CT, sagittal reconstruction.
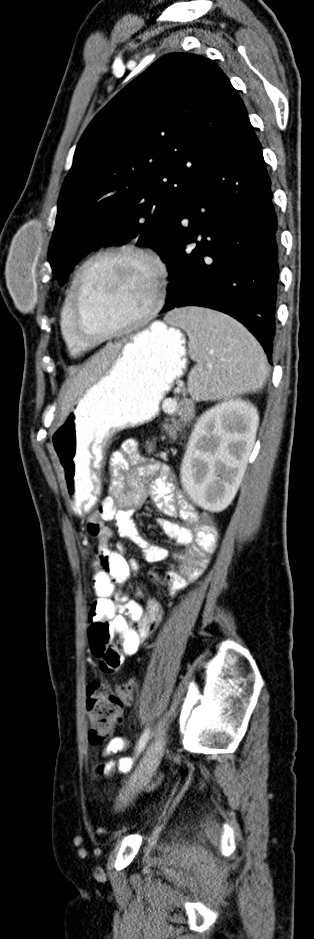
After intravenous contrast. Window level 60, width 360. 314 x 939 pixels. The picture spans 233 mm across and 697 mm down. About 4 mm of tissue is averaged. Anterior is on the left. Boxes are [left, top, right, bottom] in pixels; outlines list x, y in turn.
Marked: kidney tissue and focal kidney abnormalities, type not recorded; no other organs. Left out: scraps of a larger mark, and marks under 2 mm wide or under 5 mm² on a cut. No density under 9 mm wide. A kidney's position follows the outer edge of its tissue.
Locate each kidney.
Left kidney [178, 396, 262, 514].
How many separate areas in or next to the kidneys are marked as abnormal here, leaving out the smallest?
None.
No focal abnormality is marked in the left kidney on this image.